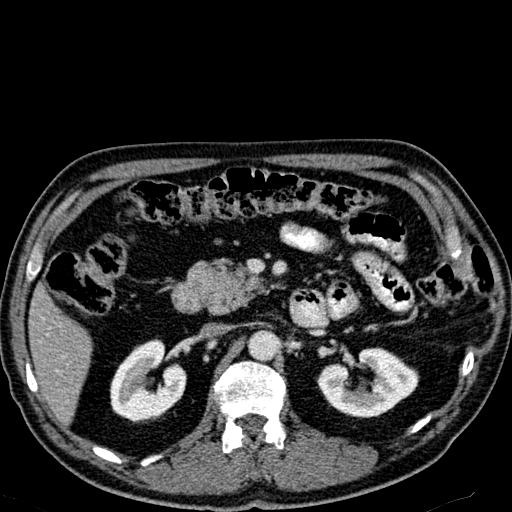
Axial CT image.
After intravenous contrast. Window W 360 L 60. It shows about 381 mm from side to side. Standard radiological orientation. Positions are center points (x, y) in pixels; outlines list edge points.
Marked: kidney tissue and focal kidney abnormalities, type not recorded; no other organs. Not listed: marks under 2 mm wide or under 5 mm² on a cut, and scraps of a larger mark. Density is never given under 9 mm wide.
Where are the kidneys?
Right kidney tissue: outline (151, 341) (160, 341) (161, 343) (163, 343) (164, 356) (161, 360) (159, 367) (154, 368) (153, 370) (150, 370) (146, 373) (144, 377) (144, 382) (142, 383) (144, 389) (148, 391) (150, 394) (155, 394) (159, 390) (159, 388) (164, 386) (165, 370) (172, 366) (180, 366) (183, 368) (185, 374) (187, 375) (187, 384) (185, 385) (184, 394) (181, 396) (181, 398) (159, 417) (150, 418) (146, 421) (129, 421) (127, 418) (117, 414) (113, 409) (113, 405) (111, 405) (111, 388) (113, 379) (117, 373) (118, 368) (132, 354) (132, 352) (139, 348) (141, 345) (150, 343). Left kidney tissue: outline (370, 348) (384, 349) (385, 351) (390, 352) (392, 355) (398, 357) (405, 366) (411, 368) (417, 374) (418, 383) (417, 387) (409, 396) (401, 400) (386, 413) (377, 415) (376, 417) (355, 417) (354, 415) (349, 415) (337, 410) (328, 402) (320, 387) (318, 386) (318, 378) (320, 377) (321, 372) (325, 367) (331, 366) (332, 364) (340, 364) (341, 366) (347, 368) (348, 371) (348, 378) (344, 384) (344, 386) (348, 390) (364, 390) (370, 392) (372, 390) (372, 384) (374, 383) (375, 373) (365, 364) (361, 364) (359, 359) (361, 351).
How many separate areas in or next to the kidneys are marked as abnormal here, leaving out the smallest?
None.
No focal abnormality is marked in either kidney on this image.